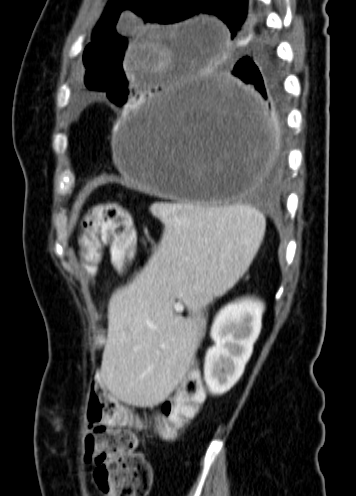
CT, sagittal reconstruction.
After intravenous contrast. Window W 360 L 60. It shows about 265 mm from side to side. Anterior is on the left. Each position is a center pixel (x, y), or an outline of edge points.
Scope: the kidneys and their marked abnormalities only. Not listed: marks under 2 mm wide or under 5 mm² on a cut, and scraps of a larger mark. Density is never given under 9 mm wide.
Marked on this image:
Left kidney tissue: outline (246, 297) (253, 297) (264, 305) (262, 312) (262, 328) (255, 343) (251, 356) (244, 368) (243, 375) (228, 392) (221, 396) (213, 395) (205, 381) (204, 371) (207, 350) (215, 342) (211, 337) (212, 324) (215, 316) (221, 307).
No focal abnormality is marked in the left kidney on this image.